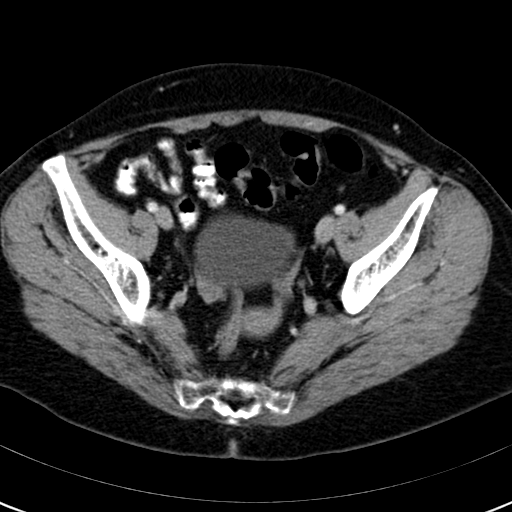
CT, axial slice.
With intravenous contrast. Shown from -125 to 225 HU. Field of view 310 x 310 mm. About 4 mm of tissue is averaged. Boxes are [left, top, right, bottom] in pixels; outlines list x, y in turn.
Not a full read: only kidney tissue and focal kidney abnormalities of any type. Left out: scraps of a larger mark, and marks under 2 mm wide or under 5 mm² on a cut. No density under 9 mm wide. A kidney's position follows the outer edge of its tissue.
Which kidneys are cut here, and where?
This slice is about 15 cm below the level of the kidneys and shows no kidney.
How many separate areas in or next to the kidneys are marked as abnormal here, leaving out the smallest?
None.